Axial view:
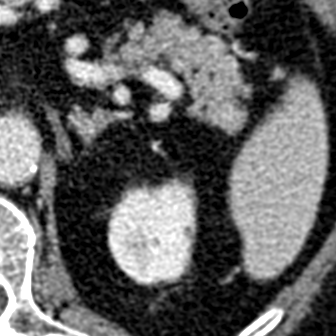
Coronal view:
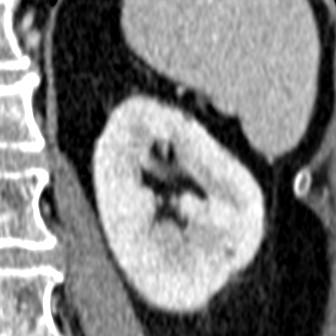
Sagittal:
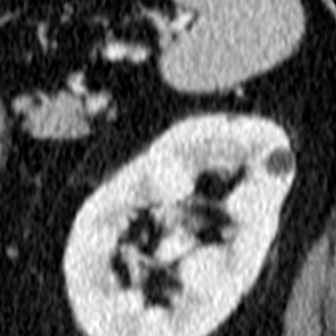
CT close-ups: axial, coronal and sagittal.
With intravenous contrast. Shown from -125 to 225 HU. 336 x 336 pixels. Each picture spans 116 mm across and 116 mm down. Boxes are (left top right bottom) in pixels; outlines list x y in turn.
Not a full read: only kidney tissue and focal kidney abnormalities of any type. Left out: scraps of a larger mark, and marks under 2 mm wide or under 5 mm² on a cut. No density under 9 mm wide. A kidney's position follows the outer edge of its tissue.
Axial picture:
The left renal parenchyma is at (103 176 199 288), at the level of its upper pole.
- Left renal focal abnormality, at (182 225 196 241); smaller than 5 mm in this plane.
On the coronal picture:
Left kidney tissue: (89 92 268 312).
Left renal focal abnormality, at (181 111 195 123); smaller than 5 mm in this plane.
Left renal focal abnormality, at (223 246 236 258); under 5 mm on this cut.
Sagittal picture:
Left kidney tissue: outline (241 116 266 117 274 121 283 130 289 139 291 150 284 152 277 149 267 158 266 167 270 173 277 177 283 177 291 171 294 172 294 178 287 202 281 211 279 231 266 256 262 269 239 303 216 330 205 335 87 335 73 311 66 291 64 279 66 244 73 224 73 218 76 213 84 205 96 187 117 169 138 155 158 135 182 118 226 117 230 121 235 121).
- Focal abnormality of the left kidney, at (225 111 240 123); under 5 mm on this cut.
- The left kidney has a focal abnormality of 10 mm, posterior upper pole, at (264 147 295 179).
Axial (182 225 196 241), coronal (181 111 195 123) and sagittal (225 111 240 123) show the same focal abnormality: left kidney, lateral upper pole, axial size under 5 mm.